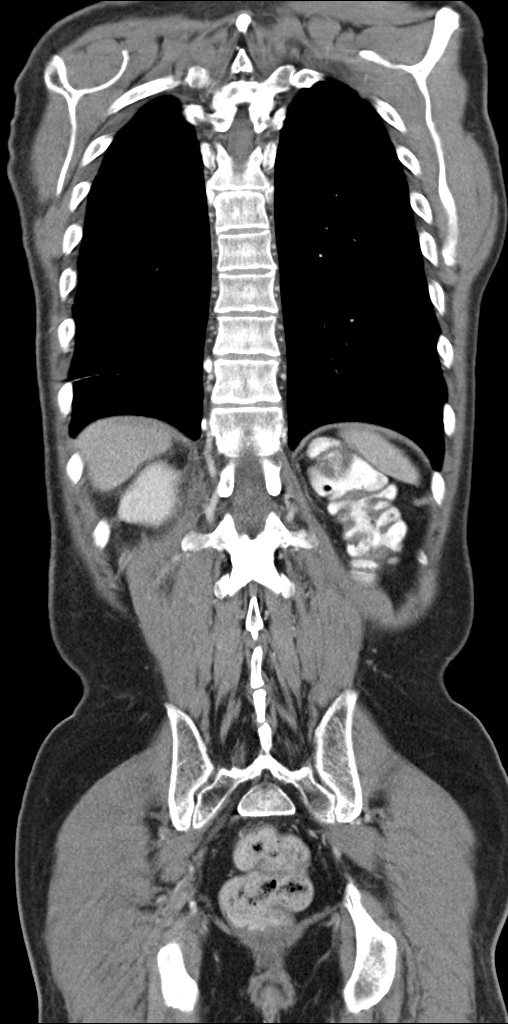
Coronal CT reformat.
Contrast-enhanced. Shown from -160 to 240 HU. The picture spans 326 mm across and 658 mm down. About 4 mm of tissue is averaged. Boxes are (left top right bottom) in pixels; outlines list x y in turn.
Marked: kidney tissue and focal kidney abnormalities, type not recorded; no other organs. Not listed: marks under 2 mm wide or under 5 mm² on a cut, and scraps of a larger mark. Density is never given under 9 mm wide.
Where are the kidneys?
The right renal parenchyma is at (117 463 180 526). No left kidney on this image.
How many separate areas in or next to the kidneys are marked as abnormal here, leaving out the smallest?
None.
The right kidney shows no marked focal lesion here.